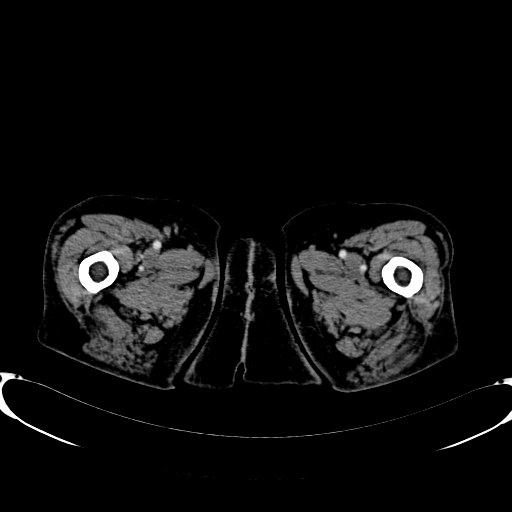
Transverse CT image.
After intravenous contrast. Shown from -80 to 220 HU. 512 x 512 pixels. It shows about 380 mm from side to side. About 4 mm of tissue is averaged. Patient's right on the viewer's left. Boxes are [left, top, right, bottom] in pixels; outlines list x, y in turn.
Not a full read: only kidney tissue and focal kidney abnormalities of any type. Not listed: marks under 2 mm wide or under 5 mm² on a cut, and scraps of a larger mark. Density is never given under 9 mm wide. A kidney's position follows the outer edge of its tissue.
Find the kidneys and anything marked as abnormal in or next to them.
This slice is roughly 22 cm below the level of the kidney and shows no kidney.